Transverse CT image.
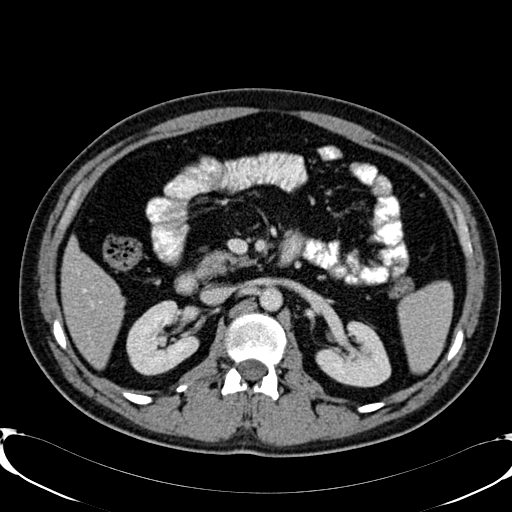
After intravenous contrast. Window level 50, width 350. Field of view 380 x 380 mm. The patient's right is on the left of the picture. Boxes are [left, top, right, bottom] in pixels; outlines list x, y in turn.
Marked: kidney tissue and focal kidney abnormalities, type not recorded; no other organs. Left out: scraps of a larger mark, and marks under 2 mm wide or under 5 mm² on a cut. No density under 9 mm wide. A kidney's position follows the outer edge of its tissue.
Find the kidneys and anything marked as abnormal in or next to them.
Right kidney [125, 299, 200, 377], at the level of its interpolar region. The left renal parenchyma is at [314, 320, 393, 388], at the level of its interpolar region.
No focal abnormality is marked in either kidney on this image.